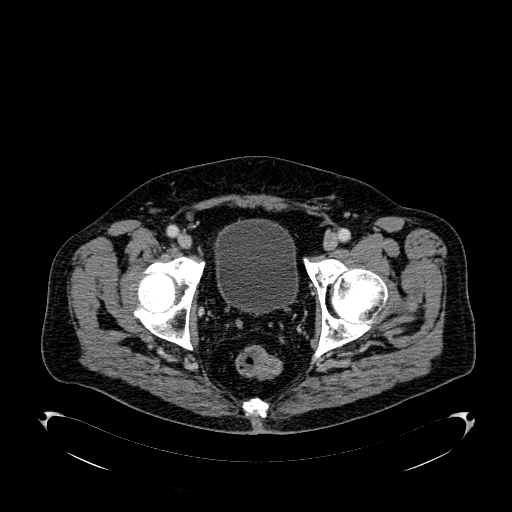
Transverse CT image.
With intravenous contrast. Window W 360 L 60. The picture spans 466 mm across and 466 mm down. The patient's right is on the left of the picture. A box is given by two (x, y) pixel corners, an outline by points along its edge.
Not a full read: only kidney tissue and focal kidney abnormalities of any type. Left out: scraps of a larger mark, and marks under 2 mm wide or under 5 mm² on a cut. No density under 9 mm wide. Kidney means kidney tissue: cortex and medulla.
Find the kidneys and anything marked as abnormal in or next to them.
This slice is roughly 19 cm below the level of the kidneys and shows no kidney.